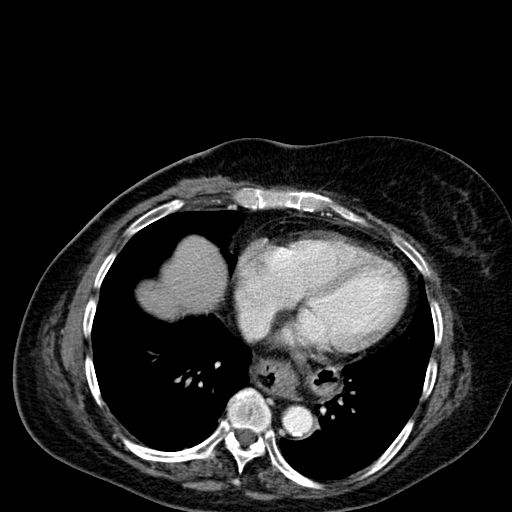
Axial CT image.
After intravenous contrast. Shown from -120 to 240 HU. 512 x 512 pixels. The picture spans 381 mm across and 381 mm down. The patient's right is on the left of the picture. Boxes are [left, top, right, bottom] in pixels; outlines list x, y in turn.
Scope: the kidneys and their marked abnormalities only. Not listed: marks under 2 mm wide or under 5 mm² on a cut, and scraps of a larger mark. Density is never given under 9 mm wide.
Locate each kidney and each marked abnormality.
This slice is about 6 cm above the level of the kidneys and shows no kidney.